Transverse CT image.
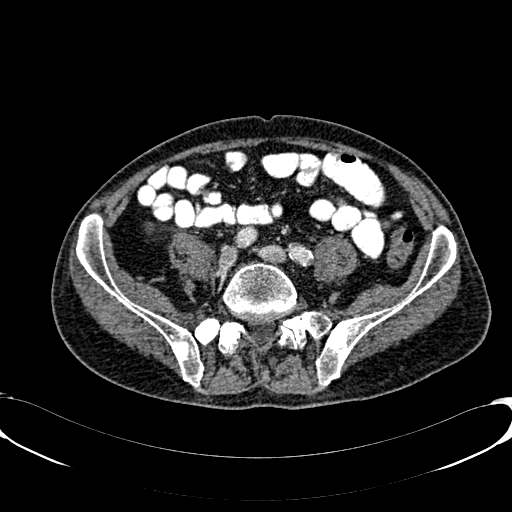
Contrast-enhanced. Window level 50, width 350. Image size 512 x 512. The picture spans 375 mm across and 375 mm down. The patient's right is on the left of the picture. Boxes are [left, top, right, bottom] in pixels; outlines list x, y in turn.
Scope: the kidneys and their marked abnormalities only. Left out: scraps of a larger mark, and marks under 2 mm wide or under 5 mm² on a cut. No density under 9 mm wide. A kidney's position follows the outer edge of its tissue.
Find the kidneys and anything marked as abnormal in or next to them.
This slice is about 6 cm below the level of the kidneys and shows no kidney.